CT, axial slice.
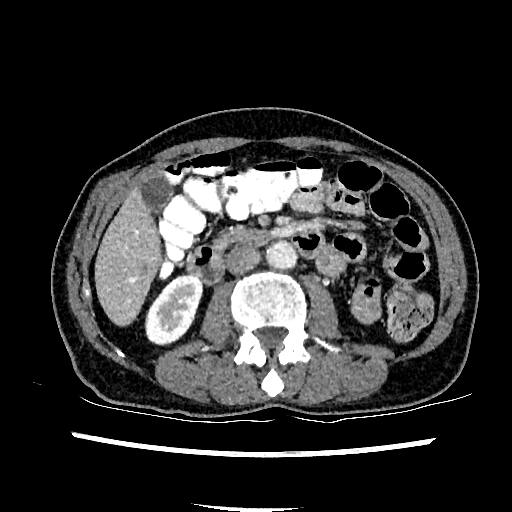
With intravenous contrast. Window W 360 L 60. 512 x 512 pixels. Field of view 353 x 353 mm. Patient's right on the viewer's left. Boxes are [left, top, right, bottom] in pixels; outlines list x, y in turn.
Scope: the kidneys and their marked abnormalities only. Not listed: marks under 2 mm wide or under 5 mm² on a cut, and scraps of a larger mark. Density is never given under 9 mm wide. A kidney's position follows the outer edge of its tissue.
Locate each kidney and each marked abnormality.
Right kidney tissue: [144, 274, 204, 346], at the level of its lower pole. The left kidney is not seen on this cut.